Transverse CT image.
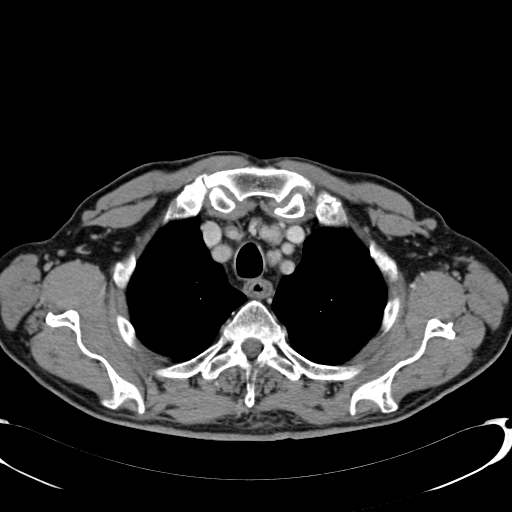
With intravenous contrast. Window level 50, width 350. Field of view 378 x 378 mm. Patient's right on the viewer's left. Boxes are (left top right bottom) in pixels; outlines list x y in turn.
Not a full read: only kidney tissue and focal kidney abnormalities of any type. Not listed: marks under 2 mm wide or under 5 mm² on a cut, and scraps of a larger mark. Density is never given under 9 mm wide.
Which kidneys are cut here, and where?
This slice is roughly 27 cm above the level of the kidneys and shows no kidney.
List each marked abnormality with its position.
None.